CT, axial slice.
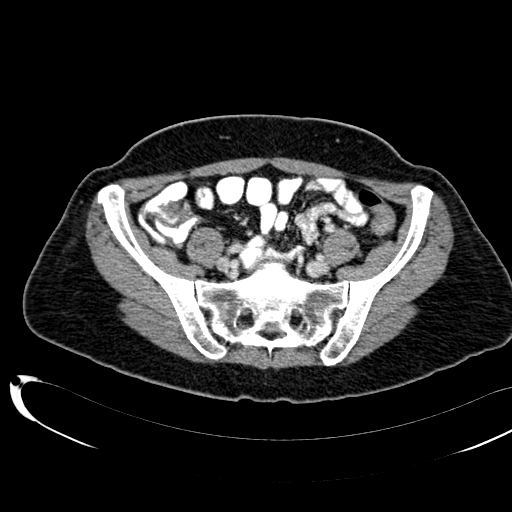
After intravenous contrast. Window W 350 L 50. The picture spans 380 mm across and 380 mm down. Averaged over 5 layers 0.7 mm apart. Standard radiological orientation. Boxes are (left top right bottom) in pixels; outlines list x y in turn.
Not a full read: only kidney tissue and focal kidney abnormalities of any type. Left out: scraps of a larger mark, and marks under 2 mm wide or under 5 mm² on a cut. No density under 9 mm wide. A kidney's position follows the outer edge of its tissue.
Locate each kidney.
The slice lies below the level of the kidneys, by roughly 7 cm; no kidney tissue is cut.
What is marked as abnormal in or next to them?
None.